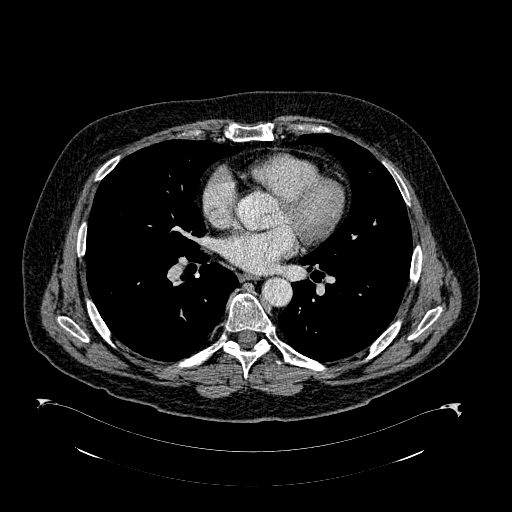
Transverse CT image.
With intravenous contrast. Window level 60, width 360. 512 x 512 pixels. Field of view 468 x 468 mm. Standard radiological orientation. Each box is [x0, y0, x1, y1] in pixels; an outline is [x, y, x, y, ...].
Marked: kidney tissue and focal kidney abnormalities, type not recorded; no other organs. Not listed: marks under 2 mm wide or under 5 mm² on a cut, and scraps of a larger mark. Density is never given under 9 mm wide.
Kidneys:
The slice lies above the level of the kidneys, by roughly 12 cm; no kidney tissue is cut.